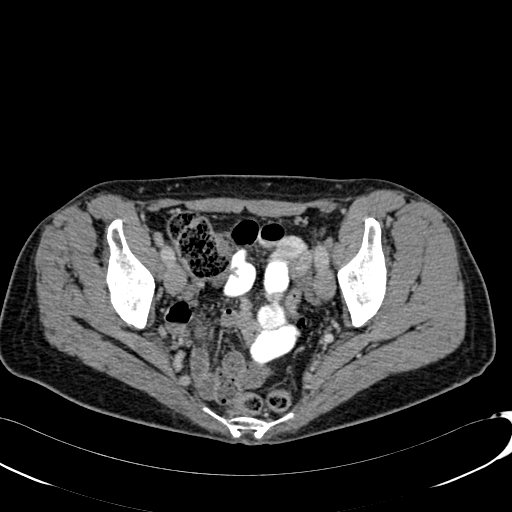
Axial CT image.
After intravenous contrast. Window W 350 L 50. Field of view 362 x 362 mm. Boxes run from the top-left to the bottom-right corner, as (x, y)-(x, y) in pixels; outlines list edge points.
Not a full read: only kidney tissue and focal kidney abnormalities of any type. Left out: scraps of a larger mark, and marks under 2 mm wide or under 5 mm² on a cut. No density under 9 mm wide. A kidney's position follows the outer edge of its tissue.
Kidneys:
This slice is roughly 15 cm below the level of the kidneys and shows no kidney.